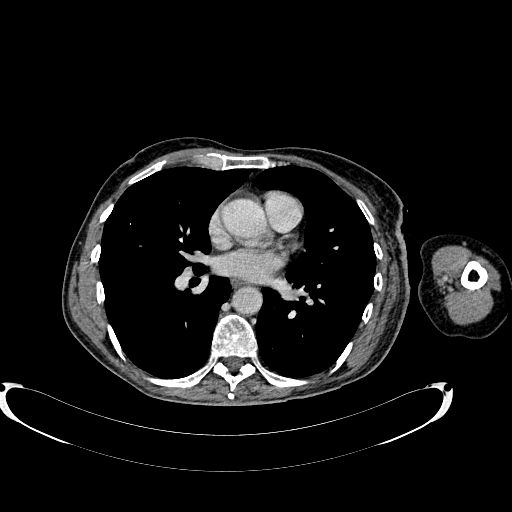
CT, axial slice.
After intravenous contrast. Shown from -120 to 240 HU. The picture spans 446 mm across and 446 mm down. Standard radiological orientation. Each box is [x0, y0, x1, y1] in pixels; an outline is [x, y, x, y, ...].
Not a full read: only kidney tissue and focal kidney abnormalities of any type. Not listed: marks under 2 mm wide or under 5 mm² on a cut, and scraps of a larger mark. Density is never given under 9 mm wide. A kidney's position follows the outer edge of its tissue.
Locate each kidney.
The slice lies above the level of the kidneys, by roughly 13 cm; no kidney tissue is cut.
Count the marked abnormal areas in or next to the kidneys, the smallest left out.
None.